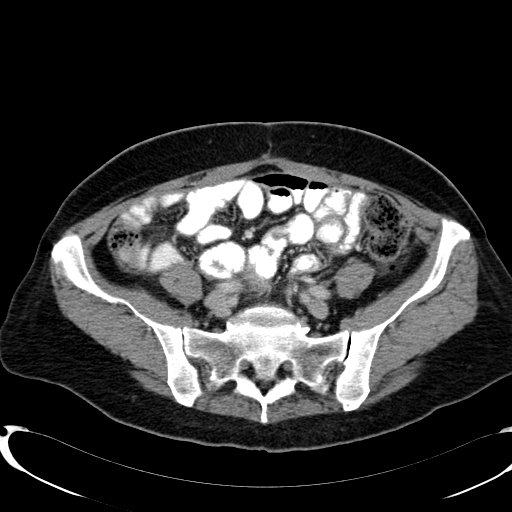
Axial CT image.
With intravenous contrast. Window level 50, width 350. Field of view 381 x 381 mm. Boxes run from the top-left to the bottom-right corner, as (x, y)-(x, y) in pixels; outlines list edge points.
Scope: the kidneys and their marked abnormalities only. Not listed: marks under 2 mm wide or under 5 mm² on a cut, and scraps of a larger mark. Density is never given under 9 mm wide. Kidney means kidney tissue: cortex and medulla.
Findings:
This slice is about 6 cm below the level of the kidneys and shows no kidney.